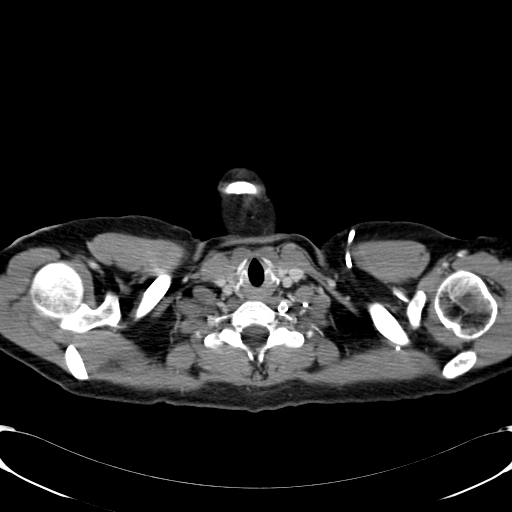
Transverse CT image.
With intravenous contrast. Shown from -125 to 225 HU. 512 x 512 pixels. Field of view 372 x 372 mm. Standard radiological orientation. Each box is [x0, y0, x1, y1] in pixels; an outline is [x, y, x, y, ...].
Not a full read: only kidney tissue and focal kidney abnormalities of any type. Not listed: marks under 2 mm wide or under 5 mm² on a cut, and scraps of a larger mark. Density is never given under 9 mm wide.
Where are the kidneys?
The slice lies above the level of the kidneys, by roughly 23 cm; no kidney tissue is cut.
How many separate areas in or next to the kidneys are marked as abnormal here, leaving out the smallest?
None.